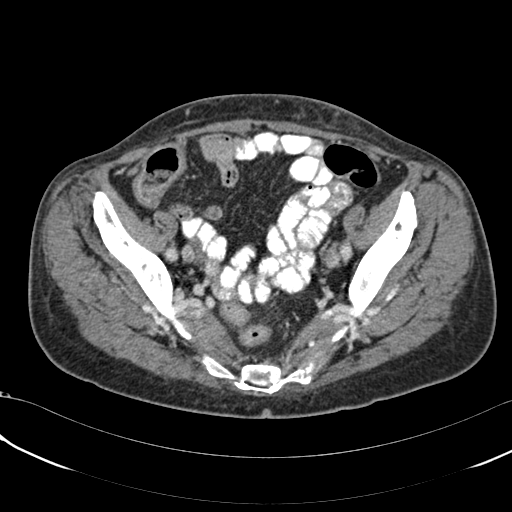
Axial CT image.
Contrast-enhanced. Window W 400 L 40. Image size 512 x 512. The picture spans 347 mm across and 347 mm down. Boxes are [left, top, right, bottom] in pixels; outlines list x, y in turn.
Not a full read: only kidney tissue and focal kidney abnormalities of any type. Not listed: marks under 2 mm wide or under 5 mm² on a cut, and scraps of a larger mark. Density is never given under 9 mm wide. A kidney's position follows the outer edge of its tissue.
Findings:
This slice is about 9 cm below the level of the kidneys and shows no kidney.